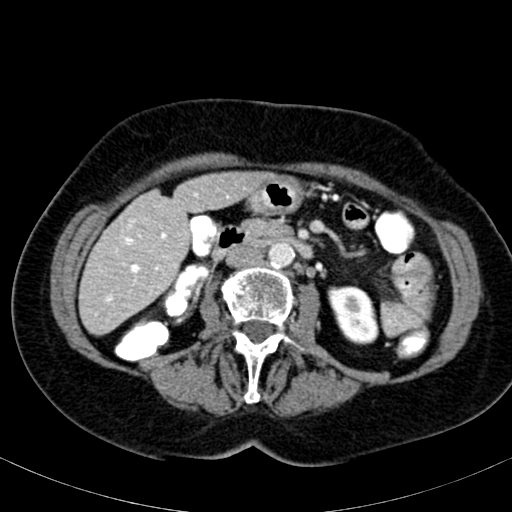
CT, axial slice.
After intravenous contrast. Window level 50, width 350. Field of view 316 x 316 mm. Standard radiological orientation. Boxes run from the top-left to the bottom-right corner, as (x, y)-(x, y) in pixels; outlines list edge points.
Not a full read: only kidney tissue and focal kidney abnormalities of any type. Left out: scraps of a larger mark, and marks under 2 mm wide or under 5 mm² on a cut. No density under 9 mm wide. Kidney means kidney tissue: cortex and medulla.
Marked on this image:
The right kidney is not seen on this cut. Left kidney tissue: (327, 285)-(380, 345), at the level of its lower pole.
No lesion is recorded in the left kidney on this cut.